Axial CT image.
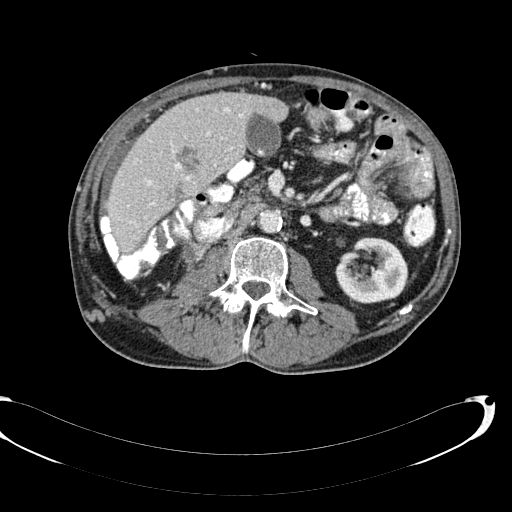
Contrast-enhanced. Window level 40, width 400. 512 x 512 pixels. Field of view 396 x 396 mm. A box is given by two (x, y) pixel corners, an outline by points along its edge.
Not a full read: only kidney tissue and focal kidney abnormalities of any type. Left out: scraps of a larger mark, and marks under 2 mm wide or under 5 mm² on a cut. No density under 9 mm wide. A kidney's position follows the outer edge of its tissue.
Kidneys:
The right renal fossa holds no kidney. Left kidney tissue: (334, 236)-(409, 305).
No abnormality is recorded in the left kidney on this cut.